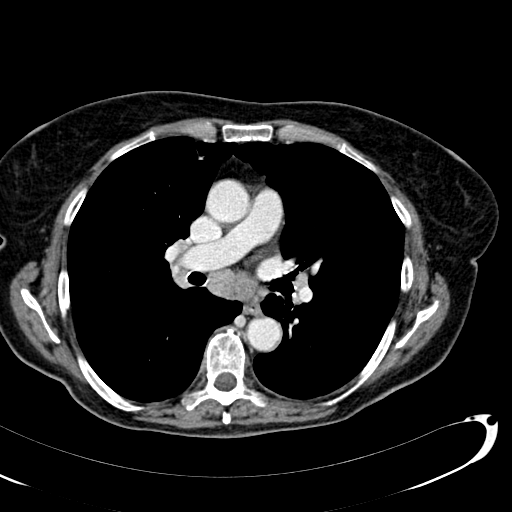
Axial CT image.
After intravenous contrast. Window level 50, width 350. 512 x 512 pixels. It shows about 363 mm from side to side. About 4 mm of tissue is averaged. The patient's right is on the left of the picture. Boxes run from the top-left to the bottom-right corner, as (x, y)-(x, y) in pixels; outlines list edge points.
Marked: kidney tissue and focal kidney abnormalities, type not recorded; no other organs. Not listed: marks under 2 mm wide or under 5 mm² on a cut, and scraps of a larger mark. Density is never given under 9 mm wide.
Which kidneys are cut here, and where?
This slice is about 14 cm above the level of the kidneys and shows no kidney.
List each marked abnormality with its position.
None.